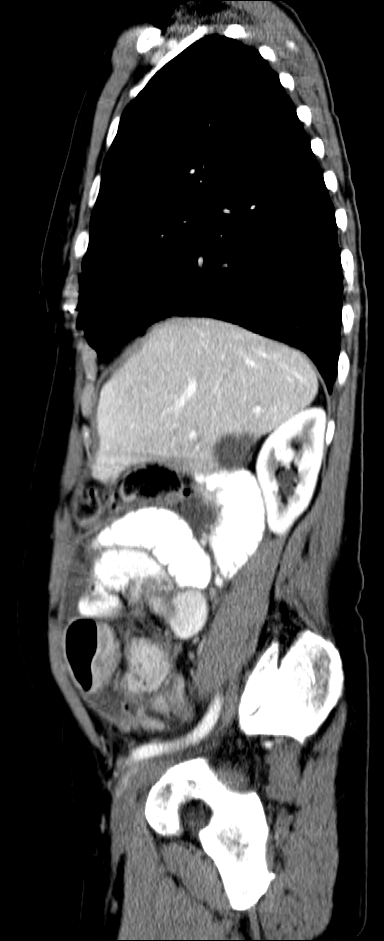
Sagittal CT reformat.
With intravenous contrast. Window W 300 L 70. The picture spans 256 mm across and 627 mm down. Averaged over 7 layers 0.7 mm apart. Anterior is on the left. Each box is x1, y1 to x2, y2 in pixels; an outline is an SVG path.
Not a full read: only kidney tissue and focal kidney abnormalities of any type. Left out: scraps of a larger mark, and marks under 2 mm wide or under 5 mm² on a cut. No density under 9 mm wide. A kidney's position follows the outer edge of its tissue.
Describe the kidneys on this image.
Right kidney tissue: outline M309 408H321L326 414L324 446L320 470L312 497L305 509L299 515L286 534H275L270 529V526L267 522L265 502L256 470L258 455L262 450L263 446L267 442L270 435H273L285 423L300 412Z.
No focal lesion is recorded in the right kidney on this cut.